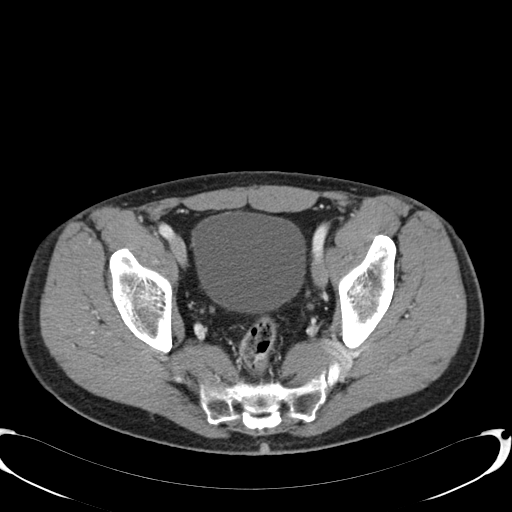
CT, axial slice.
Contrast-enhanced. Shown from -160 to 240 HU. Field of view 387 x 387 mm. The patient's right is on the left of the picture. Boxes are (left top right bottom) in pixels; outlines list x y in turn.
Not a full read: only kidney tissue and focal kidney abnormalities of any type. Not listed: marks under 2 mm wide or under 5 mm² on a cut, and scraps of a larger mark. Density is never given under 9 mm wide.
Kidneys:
No kidney is on this slice, which lies about 18 cm below the level of the kidney.